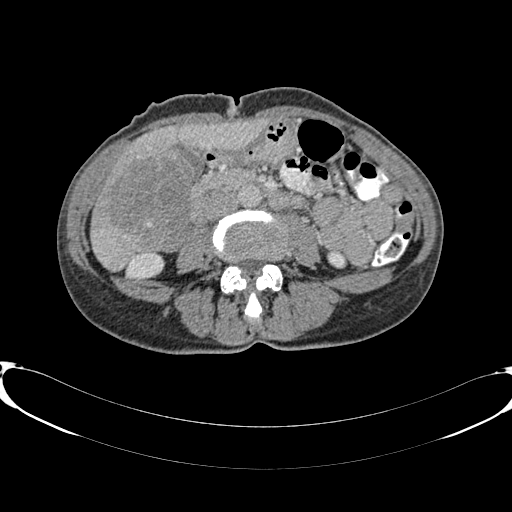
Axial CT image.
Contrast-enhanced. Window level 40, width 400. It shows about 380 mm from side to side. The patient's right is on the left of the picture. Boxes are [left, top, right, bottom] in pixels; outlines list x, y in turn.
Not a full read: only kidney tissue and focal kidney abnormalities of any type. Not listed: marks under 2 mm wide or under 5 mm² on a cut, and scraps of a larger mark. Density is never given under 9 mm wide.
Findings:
Right kidney tissue: [123, 251, 166, 282], cut through its lower third. The left renal parenchyma is at [325, 250, 348, 269], cut through its lower third.
No focal abnormality is recorded in either kidney on this cut.